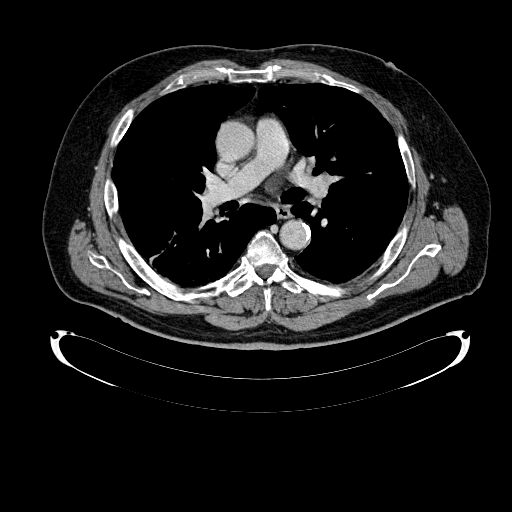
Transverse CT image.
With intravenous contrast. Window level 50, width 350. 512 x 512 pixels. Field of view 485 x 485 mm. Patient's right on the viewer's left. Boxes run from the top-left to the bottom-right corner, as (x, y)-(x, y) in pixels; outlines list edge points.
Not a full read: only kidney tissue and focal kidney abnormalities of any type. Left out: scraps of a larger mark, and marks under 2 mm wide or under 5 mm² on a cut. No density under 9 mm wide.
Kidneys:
This slice is about 15 cm above the level of the kidneys and shows no kidney.